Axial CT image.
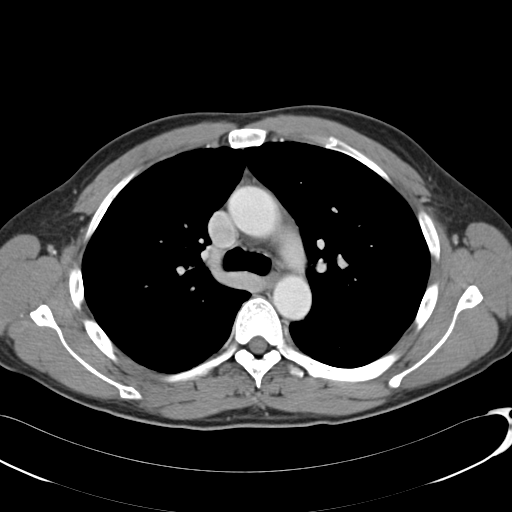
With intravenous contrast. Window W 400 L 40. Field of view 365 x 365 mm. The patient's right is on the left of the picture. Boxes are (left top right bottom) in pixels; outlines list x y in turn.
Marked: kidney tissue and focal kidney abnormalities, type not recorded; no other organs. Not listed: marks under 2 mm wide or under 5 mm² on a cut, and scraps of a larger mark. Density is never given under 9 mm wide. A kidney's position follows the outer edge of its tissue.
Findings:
The slice lies above the level of the kidneys, by about 19 cm; no kidney tissue is cut.